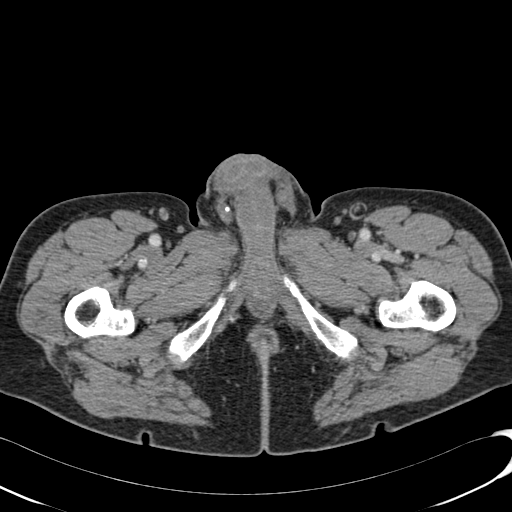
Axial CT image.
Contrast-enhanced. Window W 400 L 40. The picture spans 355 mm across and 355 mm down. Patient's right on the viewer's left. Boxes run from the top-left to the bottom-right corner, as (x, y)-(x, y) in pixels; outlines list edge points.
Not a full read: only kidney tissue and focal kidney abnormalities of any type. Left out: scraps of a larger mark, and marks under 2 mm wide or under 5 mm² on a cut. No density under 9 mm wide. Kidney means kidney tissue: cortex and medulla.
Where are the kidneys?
The slice lies below the level of the kidneys, by about 23 cm; no kidney tissue is cut.
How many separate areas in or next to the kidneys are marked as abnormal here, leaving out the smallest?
None.